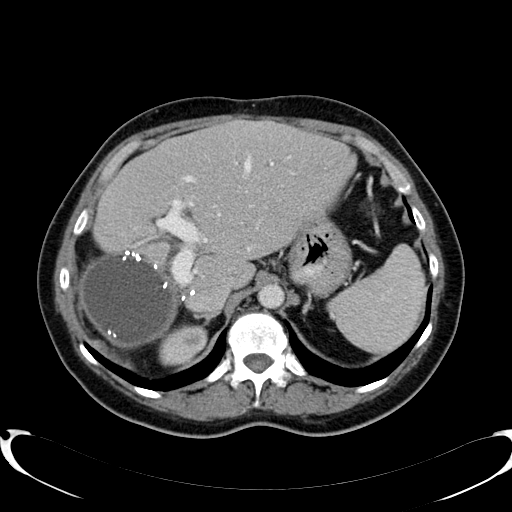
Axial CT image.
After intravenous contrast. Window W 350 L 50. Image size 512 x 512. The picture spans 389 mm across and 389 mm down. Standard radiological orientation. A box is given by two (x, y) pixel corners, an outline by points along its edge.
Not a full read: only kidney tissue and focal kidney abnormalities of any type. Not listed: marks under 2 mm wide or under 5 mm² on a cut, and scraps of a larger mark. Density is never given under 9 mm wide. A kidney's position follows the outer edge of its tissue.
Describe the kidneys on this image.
Right kidney tissue: outline (185, 327) (200, 328) (204, 331) (205, 336) (207, 333) (205, 345) (195, 355) (183, 362) (167, 364) (164, 363) (160, 357) (160, 348) (164, 340) (173, 332), cut through its upper pole. The left kidney is not seen on this cut.
The right kidney shows no marked focal abnormality here.